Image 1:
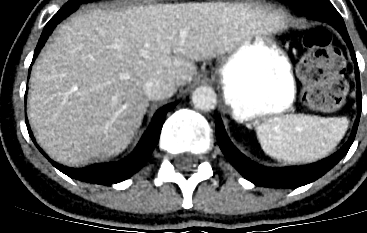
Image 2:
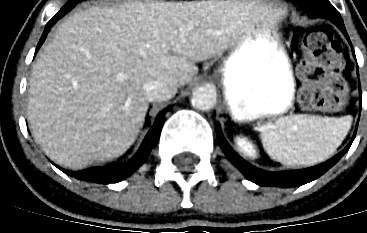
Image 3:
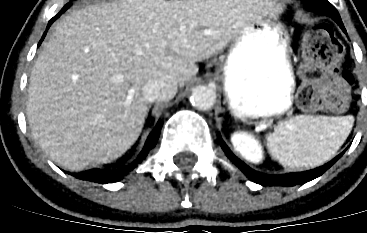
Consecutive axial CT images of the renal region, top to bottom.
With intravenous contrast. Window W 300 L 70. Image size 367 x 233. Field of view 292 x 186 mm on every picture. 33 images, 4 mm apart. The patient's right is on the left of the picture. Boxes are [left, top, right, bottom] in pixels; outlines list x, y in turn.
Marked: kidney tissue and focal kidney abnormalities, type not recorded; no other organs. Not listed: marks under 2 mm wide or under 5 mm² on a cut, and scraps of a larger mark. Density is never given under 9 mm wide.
The left kidney comes into view on image 2. No abnormality is marked on images 1 to 3.
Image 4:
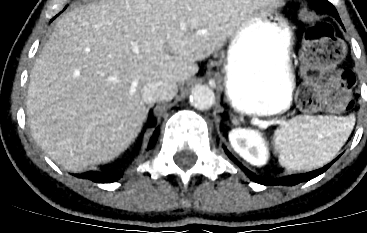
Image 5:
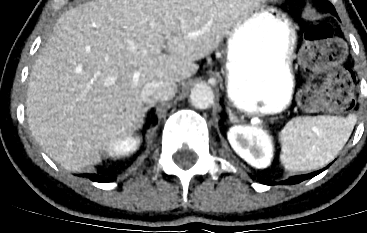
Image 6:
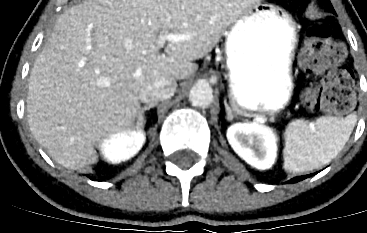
The right kidney comes into view on image 5. On image 4, left kidney [227, 127, 271, 168]. Images 4 to 6: no abnormality recorded.
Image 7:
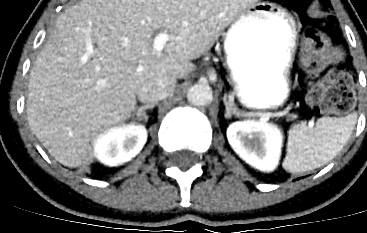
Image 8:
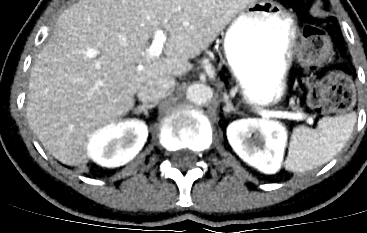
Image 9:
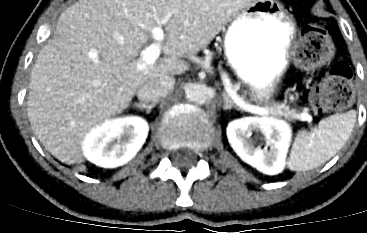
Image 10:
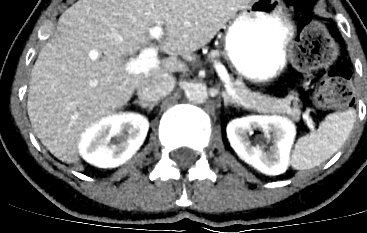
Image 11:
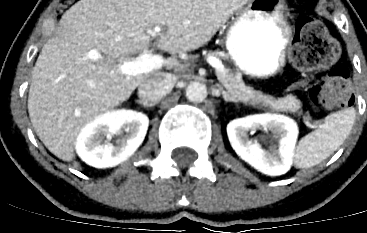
On image 9, right kidney [81, 114, 151, 170] and left kidney [224, 114, 294, 178]. Images 7 to 11: no abnormality recorded.
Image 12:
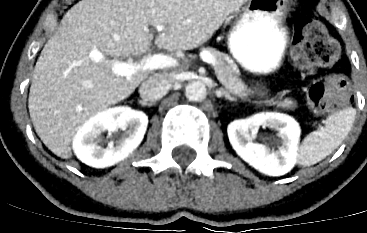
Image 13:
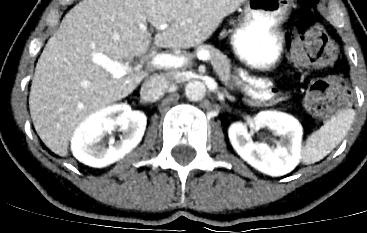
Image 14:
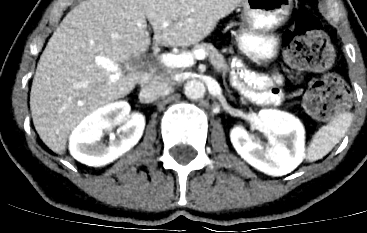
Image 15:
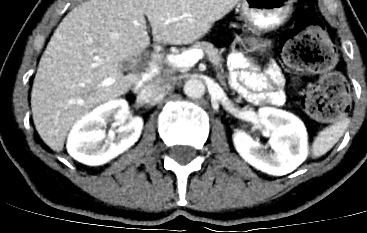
Image 15: right kidney [65, 97, 146, 167] and left kidney [231, 105, 311, 178]. Images 12 to 15: no abnormality recorded.
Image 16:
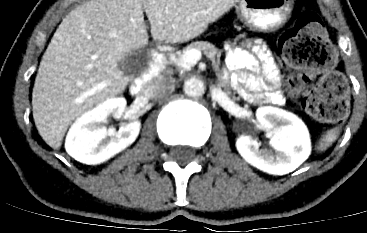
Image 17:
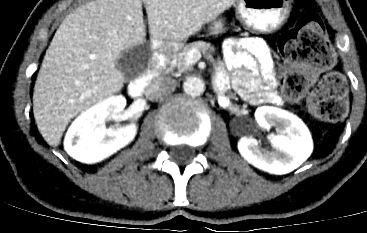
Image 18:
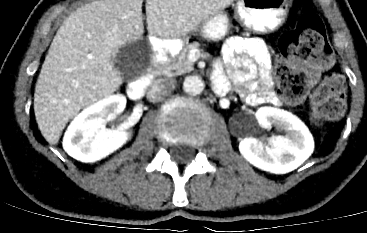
Image 16: right kidney [62, 95, 143, 167] and left kidney [234, 104, 314, 177]. Images 16 to 18: no abnormality recorded.
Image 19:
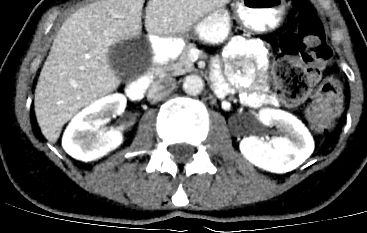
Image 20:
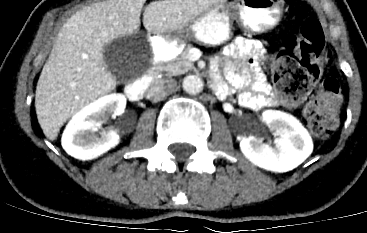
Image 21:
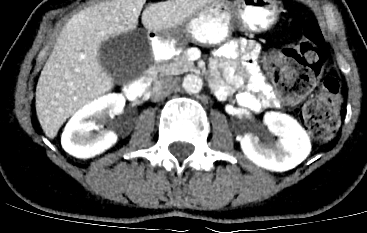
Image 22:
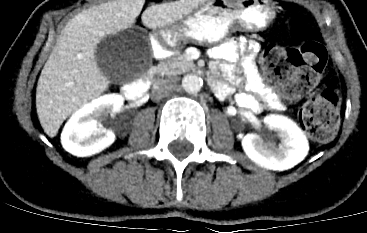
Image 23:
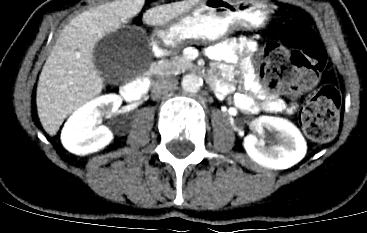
Image 21: right kidney [59, 91, 128, 161] and left kidney [239, 110, 313, 174]. Images 19 to 23: no abnormality recorded.
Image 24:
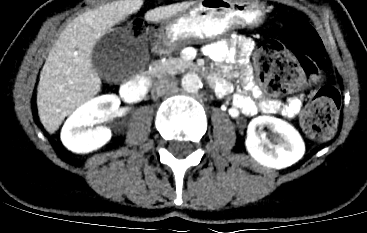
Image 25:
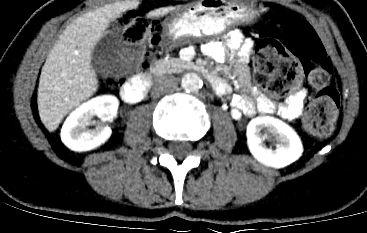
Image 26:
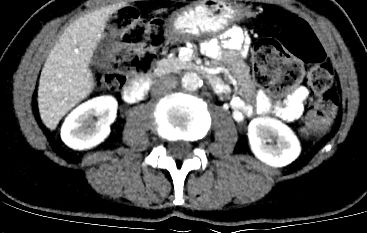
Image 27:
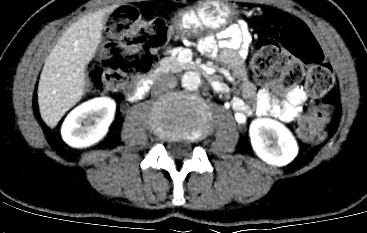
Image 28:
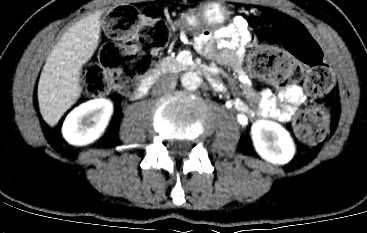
Image 26: right kidney [59, 93, 120, 152] and left kidney [247, 115, 302, 169]. Images 24 to 28: no abnormality recorded.
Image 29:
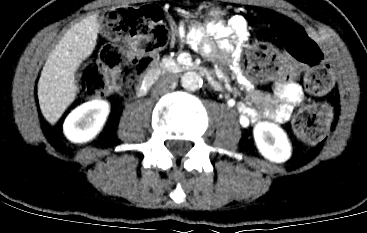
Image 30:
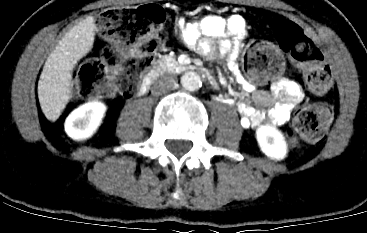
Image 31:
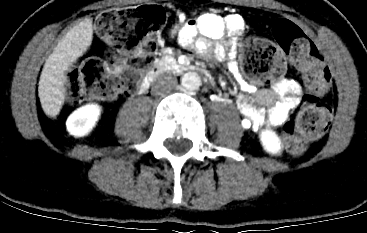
On image 30, right kidney [63, 99, 108, 142] and left kidney [255, 124, 290, 161]. Images 29 to 31: no abnormality recorded. Left kidney: last seen on image 31.
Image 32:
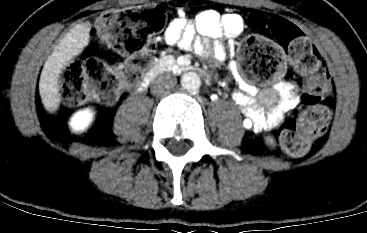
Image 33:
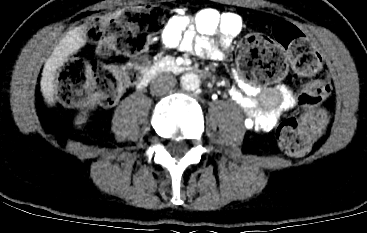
Images 32 to 33: no abnormality recorded. Right kidney: last seen on image 32.
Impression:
Right kidney: about 12.5 cm long, about 160 mL of kidney tissue, no marked abnormalities.
Left kidney: about 12.5 cm long, about 170 mL of kidney tissue, no marked abnormalities.